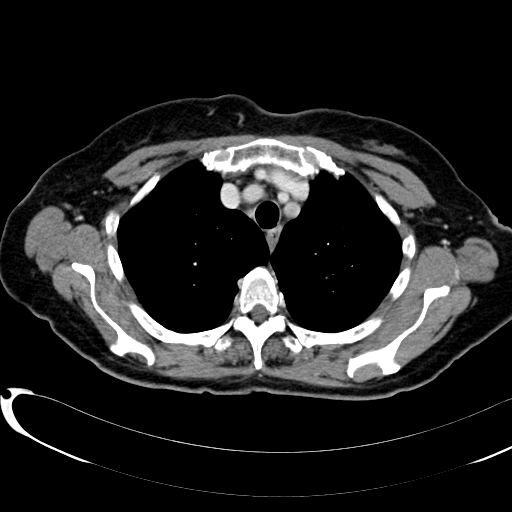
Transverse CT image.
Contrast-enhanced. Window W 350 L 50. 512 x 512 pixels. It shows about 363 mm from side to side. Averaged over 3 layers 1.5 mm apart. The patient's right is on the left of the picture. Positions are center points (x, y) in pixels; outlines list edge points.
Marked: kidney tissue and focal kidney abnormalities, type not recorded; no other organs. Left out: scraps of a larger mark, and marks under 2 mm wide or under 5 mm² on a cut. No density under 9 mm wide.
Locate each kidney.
No kidney is on this slice, which lies roughly 21 cm above the level of the kidneys.
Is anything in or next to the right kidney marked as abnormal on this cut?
No.
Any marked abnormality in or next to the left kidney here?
No.